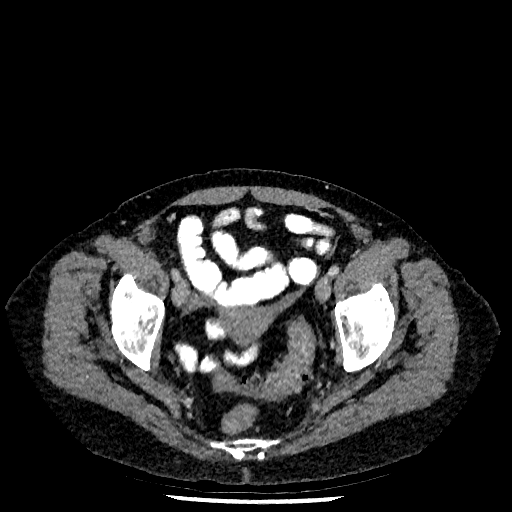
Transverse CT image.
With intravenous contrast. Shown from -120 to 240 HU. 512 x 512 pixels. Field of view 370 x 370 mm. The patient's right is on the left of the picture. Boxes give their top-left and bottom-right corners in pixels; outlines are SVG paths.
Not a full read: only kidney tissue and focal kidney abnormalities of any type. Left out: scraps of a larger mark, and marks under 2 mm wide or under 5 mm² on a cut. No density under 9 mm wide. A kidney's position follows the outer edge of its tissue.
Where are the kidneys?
The slice lies below the level of the kidneys, by about 11 cm; no kidney tissue is cut.
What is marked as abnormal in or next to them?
None.